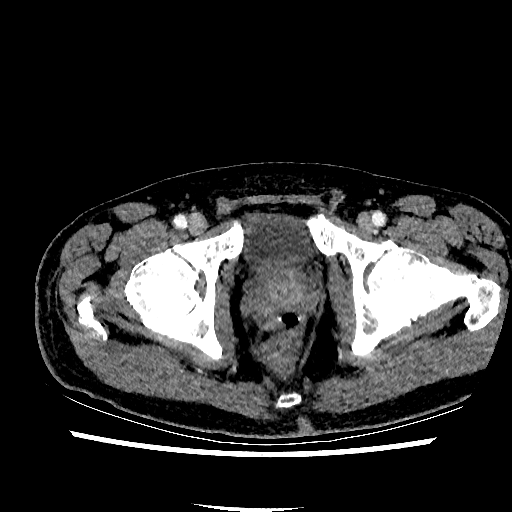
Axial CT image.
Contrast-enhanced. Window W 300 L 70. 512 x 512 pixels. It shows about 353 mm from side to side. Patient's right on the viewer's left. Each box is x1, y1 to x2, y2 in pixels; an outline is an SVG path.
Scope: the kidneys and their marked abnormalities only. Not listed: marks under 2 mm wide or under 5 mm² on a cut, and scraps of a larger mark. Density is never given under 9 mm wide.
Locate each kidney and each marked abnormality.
The slice lies below the level of the kidneys, by roughly 19 cm; no kidney tissue is cut.